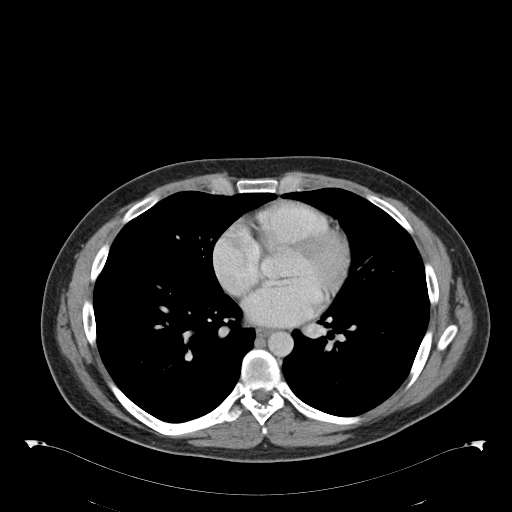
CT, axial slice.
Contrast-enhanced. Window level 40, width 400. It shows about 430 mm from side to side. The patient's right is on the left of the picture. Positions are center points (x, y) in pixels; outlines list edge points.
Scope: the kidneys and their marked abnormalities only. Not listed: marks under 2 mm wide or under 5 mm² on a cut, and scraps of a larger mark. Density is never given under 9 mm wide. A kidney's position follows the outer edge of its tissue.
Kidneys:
The slice lies above the level of the kidneys, by about 12 cm; no kidney tissue is cut.